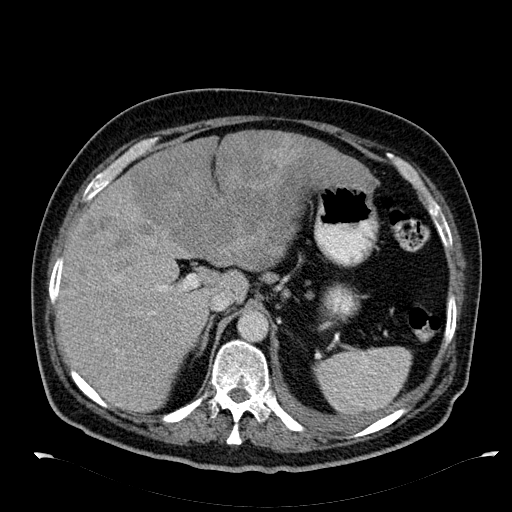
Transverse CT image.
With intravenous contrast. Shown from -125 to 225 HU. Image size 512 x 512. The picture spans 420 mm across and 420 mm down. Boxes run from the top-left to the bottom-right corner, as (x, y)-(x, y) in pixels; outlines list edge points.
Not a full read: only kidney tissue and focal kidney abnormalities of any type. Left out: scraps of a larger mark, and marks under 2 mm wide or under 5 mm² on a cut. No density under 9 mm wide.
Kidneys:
This slice is less than 3 cm above the level of the kidneys and shows no kidney.